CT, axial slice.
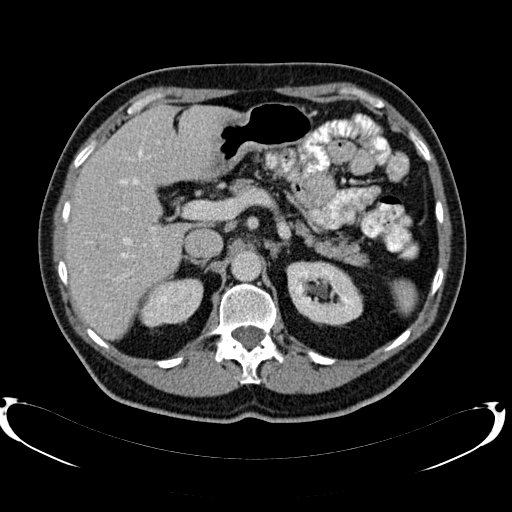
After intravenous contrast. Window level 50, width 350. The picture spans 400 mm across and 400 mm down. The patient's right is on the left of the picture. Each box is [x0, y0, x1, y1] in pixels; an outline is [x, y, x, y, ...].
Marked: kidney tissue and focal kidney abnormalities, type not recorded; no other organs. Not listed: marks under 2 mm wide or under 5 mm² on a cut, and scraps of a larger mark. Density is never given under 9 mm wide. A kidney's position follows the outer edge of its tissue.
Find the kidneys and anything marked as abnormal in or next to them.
Right kidney [140, 278, 205, 327]; the slice crosses its upper third. Left kidney tissue: [285, 260, 363, 327], cut through its upper third.
No focal abnormality is recorded in either kidney on this cut.